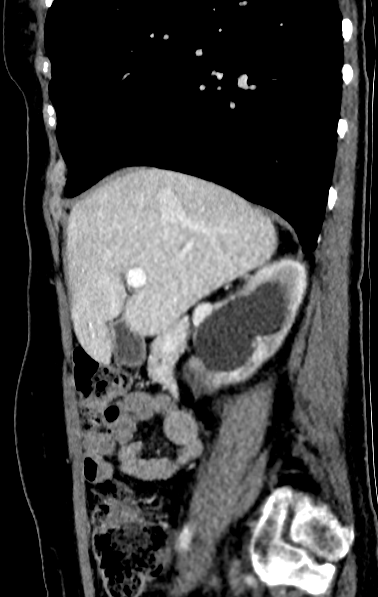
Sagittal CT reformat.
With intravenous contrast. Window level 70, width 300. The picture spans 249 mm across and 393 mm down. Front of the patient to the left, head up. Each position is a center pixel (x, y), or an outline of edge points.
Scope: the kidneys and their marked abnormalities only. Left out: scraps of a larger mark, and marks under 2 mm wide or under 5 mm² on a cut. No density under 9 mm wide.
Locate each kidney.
Right kidney tissue: outline (285, 258) (292, 258) (297, 261) (302, 261) (306, 264) (307, 287) (305, 296) (300, 306) (300, 310) (281, 349) (271, 359) (268, 360) (249, 380) (242, 383) (222, 386) (220, 388) (213, 388) (206, 382) (206, 380) (200, 373) (195, 371) (192, 366) (192, 361) (194, 359) (199, 359) (208, 368) (214, 371) (231, 371) (241, 365) (252, 354) (257, 337) (271, 334) (282, 326) (282, 324) (285, 321) (285, 314) (287, 311) (284, 300) (281, 294) (277, 291) (278, 288) (275, 282) (266, 282) (259, 287) (257, 289) (258, 291) (255, 293) (245, 292) (247, 283) (259, 270) (273, 262).
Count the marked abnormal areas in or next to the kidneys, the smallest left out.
None.
No focal lesion is recorded in the right kidney on this cut.